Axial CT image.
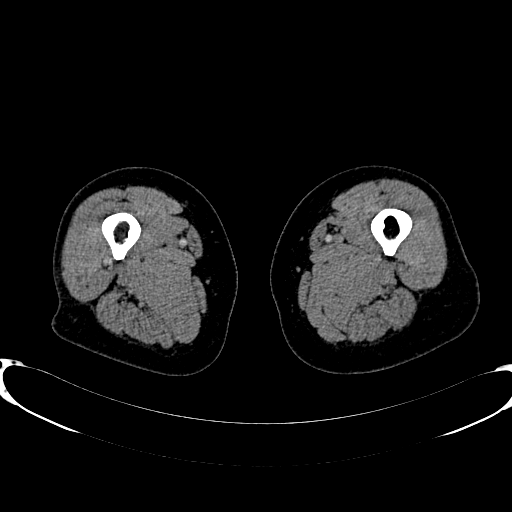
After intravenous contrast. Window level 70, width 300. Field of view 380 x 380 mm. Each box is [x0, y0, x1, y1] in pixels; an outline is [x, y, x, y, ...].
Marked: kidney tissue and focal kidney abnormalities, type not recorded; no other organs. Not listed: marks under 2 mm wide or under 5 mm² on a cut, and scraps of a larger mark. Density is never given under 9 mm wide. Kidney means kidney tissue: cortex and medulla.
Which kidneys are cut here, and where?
The slice lies below the level of the kidneys, by roughly 33 cm; no kidney tissue is cut.
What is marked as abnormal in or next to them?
None.